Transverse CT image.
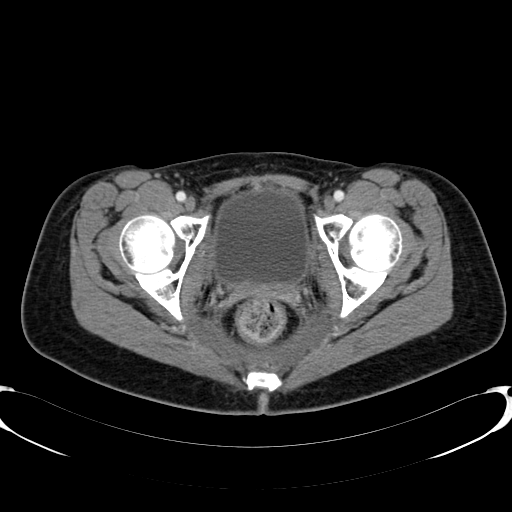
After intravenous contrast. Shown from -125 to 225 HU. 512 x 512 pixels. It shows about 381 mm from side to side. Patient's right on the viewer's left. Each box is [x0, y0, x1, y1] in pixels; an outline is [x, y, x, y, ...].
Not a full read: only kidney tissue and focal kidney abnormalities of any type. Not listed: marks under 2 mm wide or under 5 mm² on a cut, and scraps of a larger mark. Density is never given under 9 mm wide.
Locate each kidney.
No kidney is on this slice, which lies about 15 cm below the level of the kidneys.
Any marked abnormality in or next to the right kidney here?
No.
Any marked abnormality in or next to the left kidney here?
No.